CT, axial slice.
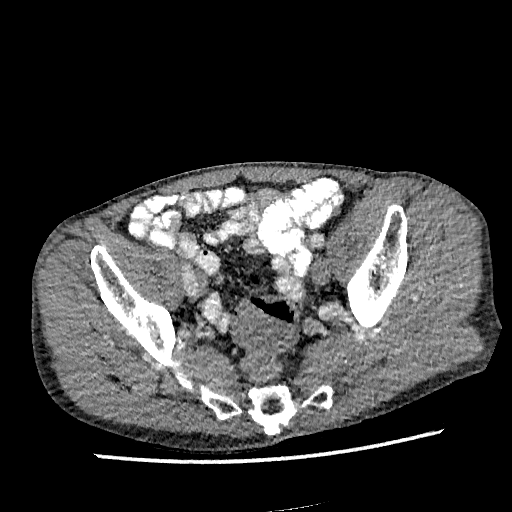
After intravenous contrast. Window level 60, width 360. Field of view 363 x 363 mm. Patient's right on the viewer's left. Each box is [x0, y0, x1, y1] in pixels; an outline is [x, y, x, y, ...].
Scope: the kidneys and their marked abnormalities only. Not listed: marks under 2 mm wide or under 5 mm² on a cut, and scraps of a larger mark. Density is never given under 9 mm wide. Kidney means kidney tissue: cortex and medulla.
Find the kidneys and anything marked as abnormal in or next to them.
No kidney is on this slice, which lies roughly 9 cm below the level of the kidneys.